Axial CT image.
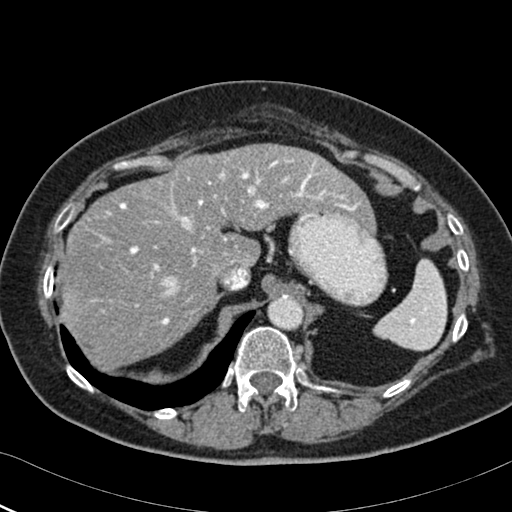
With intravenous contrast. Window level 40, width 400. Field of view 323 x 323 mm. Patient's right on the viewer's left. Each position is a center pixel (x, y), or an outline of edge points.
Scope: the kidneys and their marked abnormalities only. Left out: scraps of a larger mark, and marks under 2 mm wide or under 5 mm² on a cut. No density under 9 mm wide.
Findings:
No kidney is on this slice, which lies less than 3 cm above the level of the kidneys.